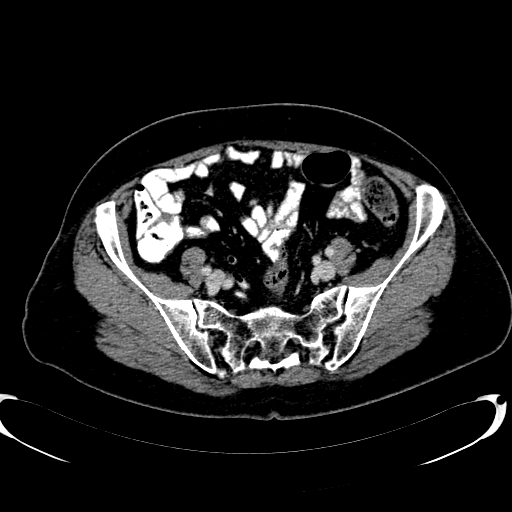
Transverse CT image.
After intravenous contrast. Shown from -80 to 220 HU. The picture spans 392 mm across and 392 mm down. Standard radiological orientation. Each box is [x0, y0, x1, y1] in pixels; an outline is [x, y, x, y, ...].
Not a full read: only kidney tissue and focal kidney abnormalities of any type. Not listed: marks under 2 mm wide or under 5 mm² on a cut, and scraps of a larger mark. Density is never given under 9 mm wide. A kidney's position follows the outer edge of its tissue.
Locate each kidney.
No kidney is on this slice, which lies roughly 7 cm below the level of the kidneys.
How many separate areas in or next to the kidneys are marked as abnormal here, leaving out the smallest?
None.